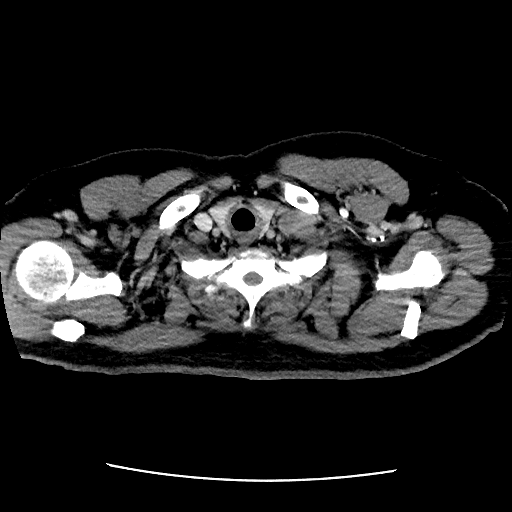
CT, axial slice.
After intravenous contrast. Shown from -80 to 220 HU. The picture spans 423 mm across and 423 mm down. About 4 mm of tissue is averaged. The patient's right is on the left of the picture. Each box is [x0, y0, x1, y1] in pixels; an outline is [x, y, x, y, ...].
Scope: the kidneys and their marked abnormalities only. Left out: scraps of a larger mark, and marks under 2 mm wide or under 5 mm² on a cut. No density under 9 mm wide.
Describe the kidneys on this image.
The slice lies above the level of the kidneys, by roughly 27 cm; no kidney tissue is cut.